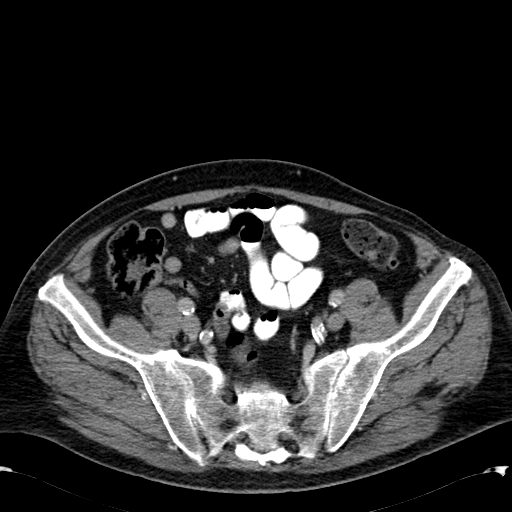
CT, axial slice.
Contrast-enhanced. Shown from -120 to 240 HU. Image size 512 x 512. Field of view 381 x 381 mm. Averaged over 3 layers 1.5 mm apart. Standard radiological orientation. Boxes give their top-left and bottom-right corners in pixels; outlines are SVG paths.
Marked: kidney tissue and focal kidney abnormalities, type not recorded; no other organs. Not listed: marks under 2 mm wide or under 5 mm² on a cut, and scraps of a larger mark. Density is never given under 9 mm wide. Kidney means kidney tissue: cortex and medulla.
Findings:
The slice lies below the level of the kidneys, by about 10 cm; no kidney tissue is cut.